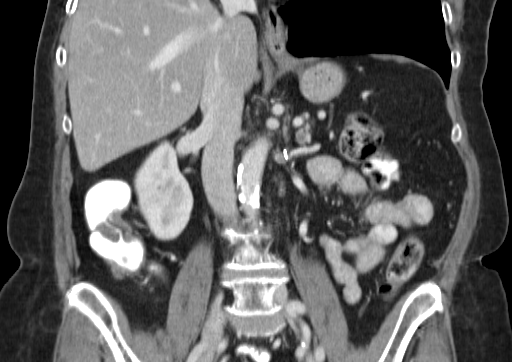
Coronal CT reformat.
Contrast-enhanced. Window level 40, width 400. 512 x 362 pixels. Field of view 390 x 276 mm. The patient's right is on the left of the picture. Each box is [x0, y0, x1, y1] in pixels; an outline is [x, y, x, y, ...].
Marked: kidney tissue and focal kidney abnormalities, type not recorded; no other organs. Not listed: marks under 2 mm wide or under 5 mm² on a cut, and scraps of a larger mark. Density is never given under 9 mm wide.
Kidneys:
Right kidney tissue: outline [164, 142, 172, 144, 174, 147, 177, 164, 179, 166, 181, 173, 188, 182, 193, 196, 193, 207, 185, 228, 179, 236, 174, 240, 170, 241, 159, 240, 151, 231, 147, 221, 139, 208, 138, 194, 135, 188, 135, 178, 137, 176, 140, 166, 143, 164, 147, 157, 160, 144]. The left kidney is not seen on this cut.
No focal lesion is recorded in the right kidney on this cut.